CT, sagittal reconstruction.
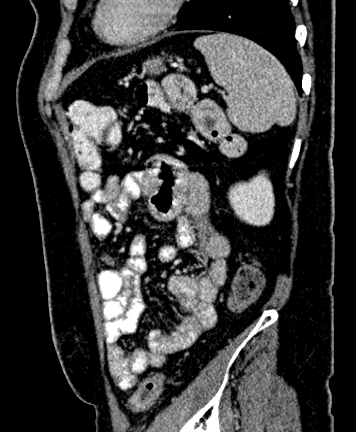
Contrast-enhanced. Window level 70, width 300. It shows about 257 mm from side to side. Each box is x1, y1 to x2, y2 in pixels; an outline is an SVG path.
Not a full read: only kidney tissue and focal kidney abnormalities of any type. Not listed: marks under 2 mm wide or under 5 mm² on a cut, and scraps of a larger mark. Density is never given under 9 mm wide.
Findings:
Left kidney tissue: outline M258 176H266L271 181L273 188V196L275 199L274 215L269 223L264 226H254L239 219L236 216L234 207L230 204L229 201V192L231 189H233L236 185L242 182L251 180Z.
No lesion is recorded in the left kidney on this cut.